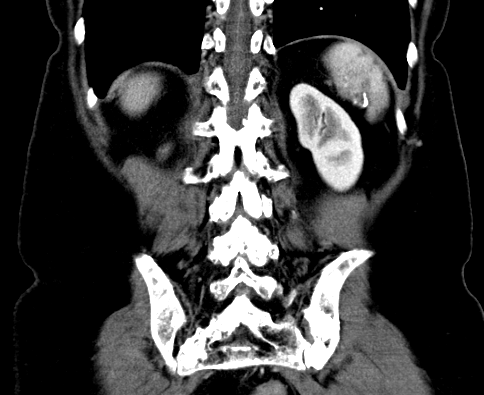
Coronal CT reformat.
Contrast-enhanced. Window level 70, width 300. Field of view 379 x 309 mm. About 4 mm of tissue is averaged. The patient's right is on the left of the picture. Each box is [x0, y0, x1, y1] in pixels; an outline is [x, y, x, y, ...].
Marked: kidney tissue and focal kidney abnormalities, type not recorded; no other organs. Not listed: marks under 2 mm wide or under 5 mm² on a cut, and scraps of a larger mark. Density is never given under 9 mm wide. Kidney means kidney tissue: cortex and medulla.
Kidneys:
No right kidney on this image. Left kidney tissue: [289, 81, 366, 190].
The left kidney shows no marked focal lesion here.